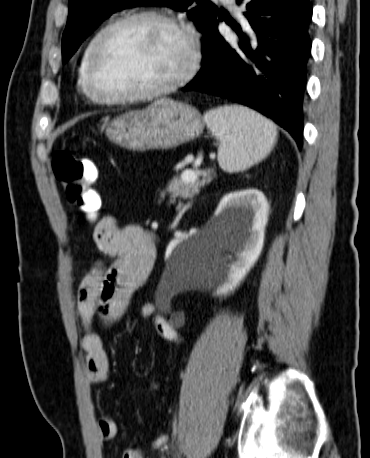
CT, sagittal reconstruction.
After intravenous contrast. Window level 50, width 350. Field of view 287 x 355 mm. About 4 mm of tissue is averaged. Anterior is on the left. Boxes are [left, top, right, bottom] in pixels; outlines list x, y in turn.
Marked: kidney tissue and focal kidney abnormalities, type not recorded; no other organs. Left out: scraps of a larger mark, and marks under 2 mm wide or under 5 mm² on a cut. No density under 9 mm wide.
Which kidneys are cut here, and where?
Left kidney tissue: [213, 187, 271, 297].
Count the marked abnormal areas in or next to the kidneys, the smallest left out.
None.
No focal abnormality is marked in the left kidney on this image.